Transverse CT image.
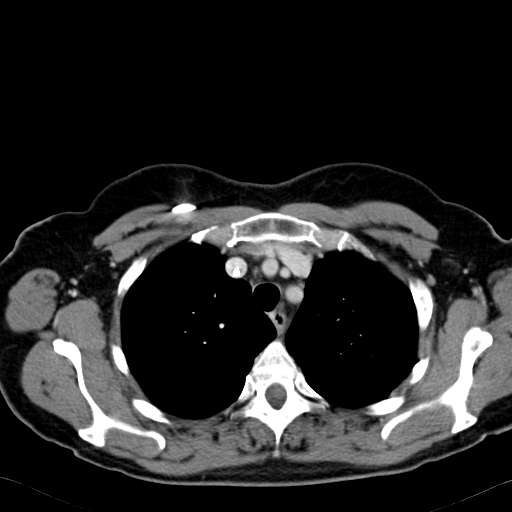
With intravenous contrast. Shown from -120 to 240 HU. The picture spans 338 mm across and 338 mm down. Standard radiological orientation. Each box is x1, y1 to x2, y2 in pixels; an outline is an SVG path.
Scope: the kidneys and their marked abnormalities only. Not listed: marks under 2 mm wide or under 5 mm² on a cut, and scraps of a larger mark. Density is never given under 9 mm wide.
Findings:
The slice lies above the level of the kidneys, by about 18 cm; no kidney tissue is cut.